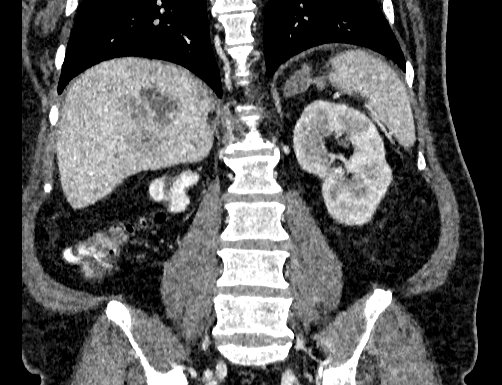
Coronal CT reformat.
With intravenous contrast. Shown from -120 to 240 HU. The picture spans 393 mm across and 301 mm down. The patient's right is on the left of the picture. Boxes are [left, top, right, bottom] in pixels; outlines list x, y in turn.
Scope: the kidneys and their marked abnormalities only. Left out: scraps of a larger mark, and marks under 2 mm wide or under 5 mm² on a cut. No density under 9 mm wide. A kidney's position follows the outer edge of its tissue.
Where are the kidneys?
No right kidney on this image. Left kidney [292, 99, 393, 225].
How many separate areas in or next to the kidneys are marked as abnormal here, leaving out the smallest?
None.
No focal lesion is recorded in the left kidney on this cut.